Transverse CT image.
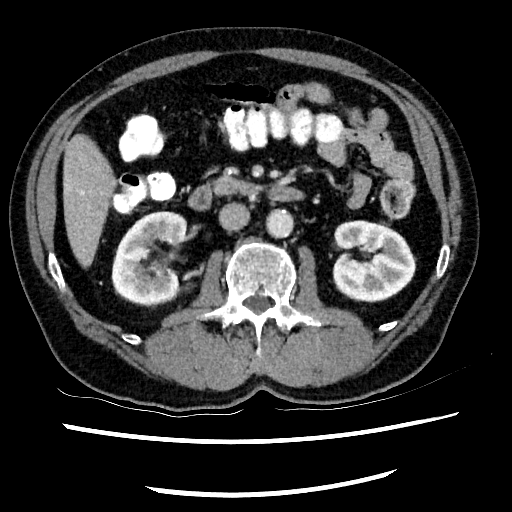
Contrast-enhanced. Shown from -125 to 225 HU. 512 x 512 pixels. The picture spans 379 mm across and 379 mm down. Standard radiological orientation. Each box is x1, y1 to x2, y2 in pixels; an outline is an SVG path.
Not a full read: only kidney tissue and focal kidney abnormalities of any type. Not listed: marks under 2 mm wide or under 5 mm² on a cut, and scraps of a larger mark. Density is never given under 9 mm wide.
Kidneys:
The right renal parenchyma is at x1=110 y1=210 x2=187 y2=306. Left kidney tissue: x1=332 y1=218 x2=417 y2=303, at the level of its mid portion.
No focal abnormality is recorded in either kidney on this cut.